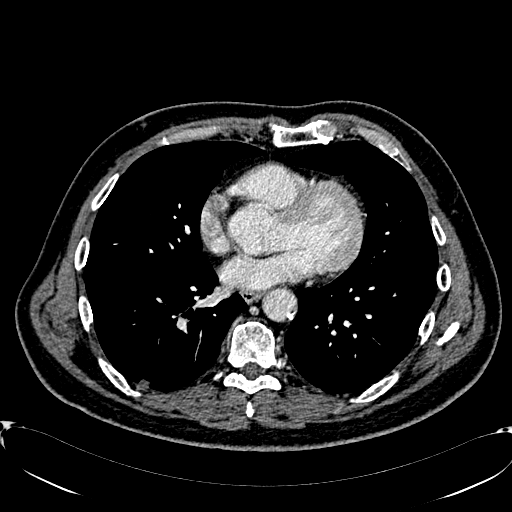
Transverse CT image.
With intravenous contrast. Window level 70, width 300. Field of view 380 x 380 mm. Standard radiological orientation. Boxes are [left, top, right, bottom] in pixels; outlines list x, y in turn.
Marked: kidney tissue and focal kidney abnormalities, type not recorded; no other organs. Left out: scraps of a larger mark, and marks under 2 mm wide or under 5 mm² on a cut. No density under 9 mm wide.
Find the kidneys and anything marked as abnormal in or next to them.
No kidney is on this slice, which lies roughly 10 cm above the level of the kidney.